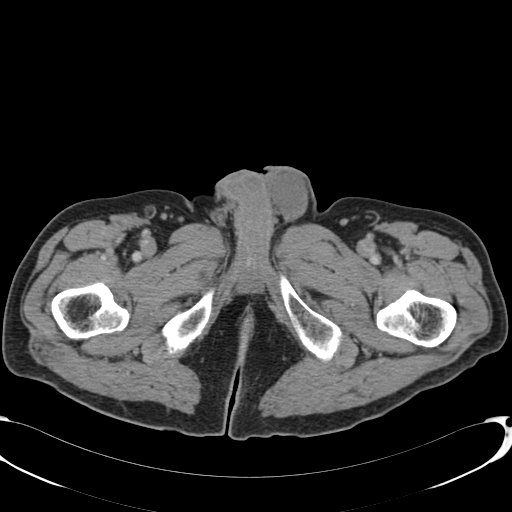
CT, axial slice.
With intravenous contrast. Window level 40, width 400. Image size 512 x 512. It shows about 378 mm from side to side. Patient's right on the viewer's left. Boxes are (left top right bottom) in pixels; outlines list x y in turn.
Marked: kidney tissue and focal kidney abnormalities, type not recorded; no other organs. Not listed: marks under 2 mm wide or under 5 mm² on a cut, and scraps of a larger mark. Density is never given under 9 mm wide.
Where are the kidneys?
The slice lies below the level of the kidneys, by about 21 cm; no kidney tissue is cut.
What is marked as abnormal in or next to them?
None.